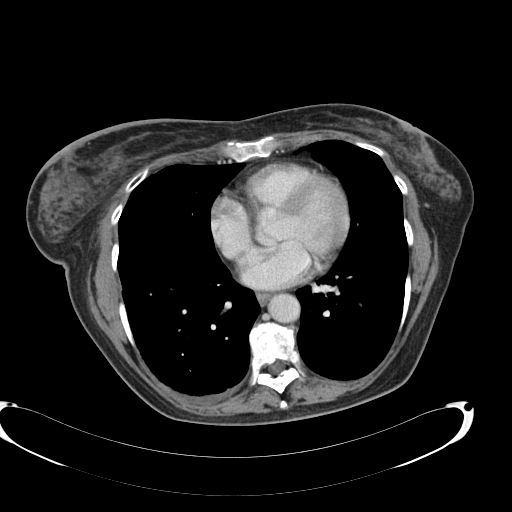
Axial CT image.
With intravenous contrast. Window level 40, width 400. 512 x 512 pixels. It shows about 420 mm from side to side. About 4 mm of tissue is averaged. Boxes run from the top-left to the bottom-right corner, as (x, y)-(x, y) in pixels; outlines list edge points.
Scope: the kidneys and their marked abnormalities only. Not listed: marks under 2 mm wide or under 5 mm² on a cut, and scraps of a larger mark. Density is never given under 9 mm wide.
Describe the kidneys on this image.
The slice lies above the level of the kidneys, by about 9 cm; no kidney tissue is cut.